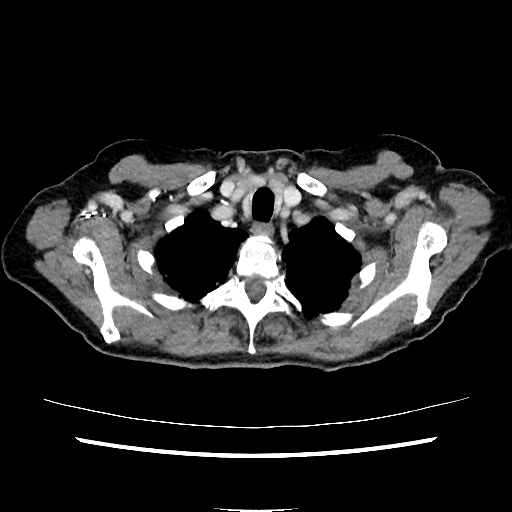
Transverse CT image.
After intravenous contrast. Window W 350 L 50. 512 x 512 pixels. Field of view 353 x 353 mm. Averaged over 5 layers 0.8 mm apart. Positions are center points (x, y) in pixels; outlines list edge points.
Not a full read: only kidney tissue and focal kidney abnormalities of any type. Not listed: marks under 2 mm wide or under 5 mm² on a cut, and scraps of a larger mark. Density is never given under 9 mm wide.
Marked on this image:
This slice is roughly 23 cm above the level of the kidneys and shows no kidney.